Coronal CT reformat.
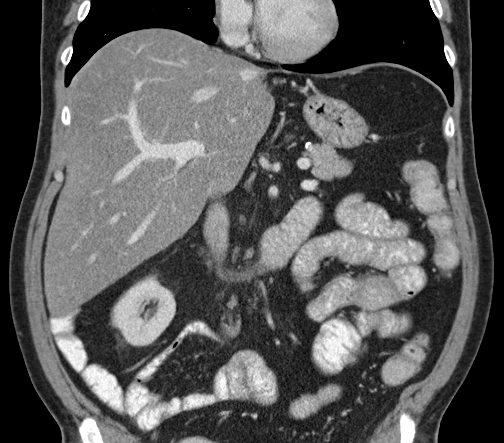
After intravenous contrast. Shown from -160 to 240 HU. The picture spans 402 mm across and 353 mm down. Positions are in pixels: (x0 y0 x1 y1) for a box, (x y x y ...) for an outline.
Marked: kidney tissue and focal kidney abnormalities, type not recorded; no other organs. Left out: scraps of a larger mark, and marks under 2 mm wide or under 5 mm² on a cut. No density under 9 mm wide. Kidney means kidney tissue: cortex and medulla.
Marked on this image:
Right kidney tissue: outline (149 277 153 277 162 286 172 293 176 303 176 311 168 327 152 344 148 346 138 347 130 345 120 331 114 326 113 311 116 303 130 288 140 281). The left kidney is not seen on this cut.
The right kidney shows no marked focal lesion here.